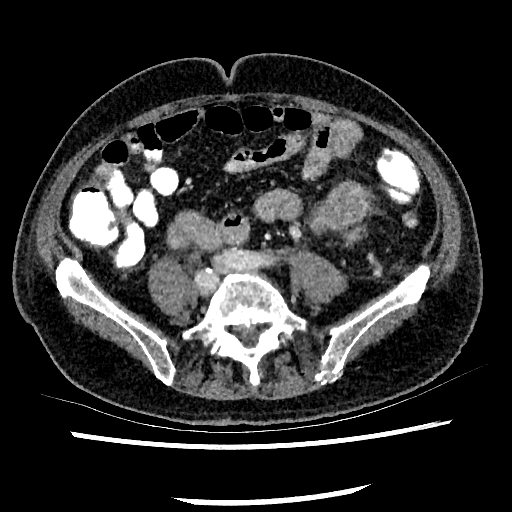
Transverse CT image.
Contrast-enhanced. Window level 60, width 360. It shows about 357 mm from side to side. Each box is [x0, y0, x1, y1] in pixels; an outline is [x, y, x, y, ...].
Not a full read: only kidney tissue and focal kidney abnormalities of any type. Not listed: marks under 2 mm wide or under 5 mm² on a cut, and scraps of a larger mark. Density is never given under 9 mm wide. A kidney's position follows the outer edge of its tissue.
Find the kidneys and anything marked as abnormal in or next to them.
The right kidney is not seen on this cut. On the left, this cut meets only the focal lesion; it joins the kidney tissue on other slices.
[{"finding": "focal lesion", "kidney": "left", "size": "4.6 x 2.8 cm", "density": "mean about 75 HU", "location": "[310, 181, 368, 233]"}]